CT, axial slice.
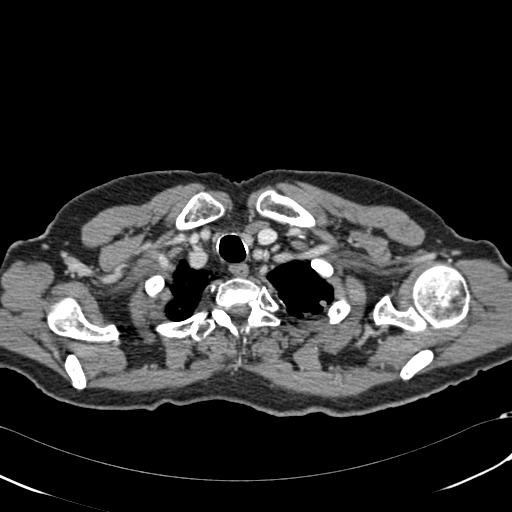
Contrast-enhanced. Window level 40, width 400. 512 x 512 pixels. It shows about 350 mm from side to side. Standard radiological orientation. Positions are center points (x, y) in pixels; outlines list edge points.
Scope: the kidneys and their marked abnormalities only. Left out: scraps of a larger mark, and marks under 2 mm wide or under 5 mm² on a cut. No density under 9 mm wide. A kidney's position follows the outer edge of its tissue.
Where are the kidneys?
The slice lies above the level of the kidneys, by roughly 26 cm; no kidney tissue is cut.
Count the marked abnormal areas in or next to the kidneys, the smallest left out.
None.